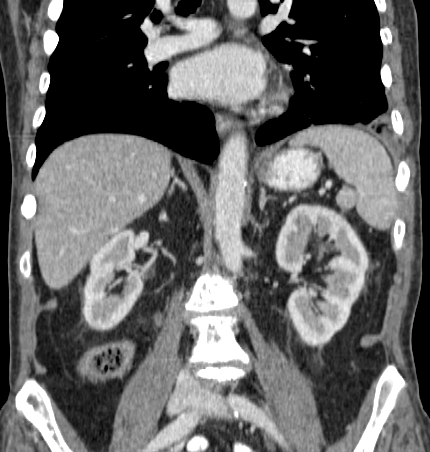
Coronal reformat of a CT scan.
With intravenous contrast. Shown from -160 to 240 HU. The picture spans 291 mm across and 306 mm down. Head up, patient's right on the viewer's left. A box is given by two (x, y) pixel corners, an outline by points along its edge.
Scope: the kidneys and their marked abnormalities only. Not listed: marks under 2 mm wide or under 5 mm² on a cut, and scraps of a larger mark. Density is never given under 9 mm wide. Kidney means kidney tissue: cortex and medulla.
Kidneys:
Right kidney tissue: outline (123, 230) (131, 230) (135, 233) (135, 235) (138, 238) (138, 249) (135, 252) (135, 257) (131, 265) (131, 267) (135, 272) (139, 274) (142, 279) (142, 294) (137, 300) (131, 312) (119, 325) (112, 330) (108, 330) (106, 332) (93, 330) (86, 323) (85, 318) (83, 316) (83, 288) (85, 286) (86, 279) (91, 271) (92, 255) (114, 233) (121, 232). Left kidney tissue: outline (300, 204) (314, 204) (316, 206) (321, 206) (323, 208) (331, 210) (338, 215) (342, 215) (362, 243) (367, 252) (368, 257) (368, 266) (365, 271) (364, 287) (350, 309) (348, 320) (343, 328) (322, 347) (314, 347) (312, 345) (309, 345) (302, 339) (291, 320) (289, 312) (289, 299) (290, 294) (297, 288) (300, 288) (304, 283) (316, 289) (317, 297) (319, 299) (321, 297) (321, 291) (325, 287) (327, 282) (327, 280) (325, 277) (329, 275) (332, 265) (331, 262) (338, 254) (335, 252) (333, 241) (327, 237) (310, 238) (306, 249) (306, 253) (308, 257) (306, 258) (304, 272) (288, 272) (277, 263) (276, 259) (276, 245) (278, 243) (281, 232) (289, 215).
No focal abnormality is marked in either kidney on this image.